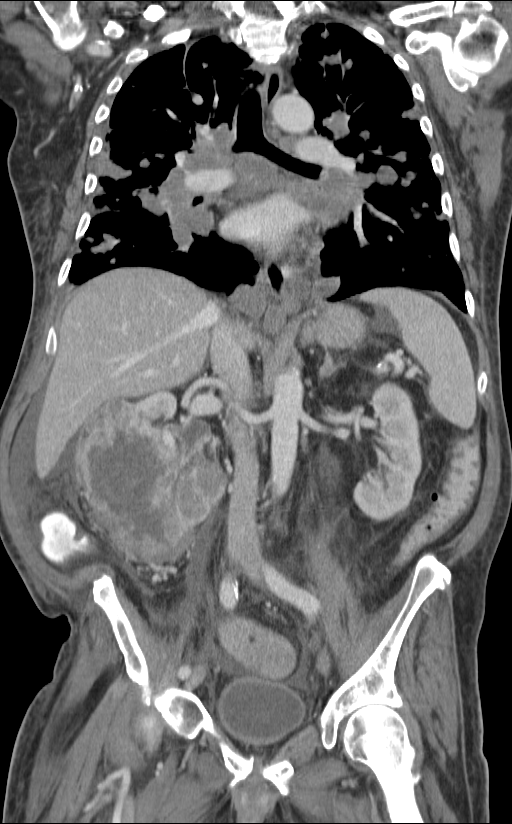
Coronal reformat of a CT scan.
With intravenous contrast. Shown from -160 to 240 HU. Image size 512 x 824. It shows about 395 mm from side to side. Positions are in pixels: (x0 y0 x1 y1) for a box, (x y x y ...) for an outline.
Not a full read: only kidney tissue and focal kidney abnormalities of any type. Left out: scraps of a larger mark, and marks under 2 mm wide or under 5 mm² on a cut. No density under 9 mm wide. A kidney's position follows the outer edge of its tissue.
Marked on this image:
Right kidney tissue: outline (158 391 170 391 174 395 176 401 176 409 174 415 172 417 163 416 157 420 152 418 146 412 141 412 139 410 134 409 137 404 145 398 155 394). Left kidney tissue: (352 382 424 523).
135 by 117 mm focal abnormality of the right kidney, outline (114 397 122 397 132 403 136 410 147 412 150 414 154 419 150 421 150 423 163 432 170 432 170 434 175 440 176 447 178 449 186 449 186 456 190 461 206 459 213 464 217 465 228 479 224 486 221 497 221 507 215 511 203 524 204 525 210 525 212 527 213 529 211 534 206 538 196 541 195 544 184 554 184 556 173 562 164 562 161 564 142 564 137 562 136 560 140 559 139 558 136 558 130 554 126 554 118 550 121 546 120 545 112 544 114 541 107 531 99 531 96 525 88 523 86 520 81 519 82 514 85 512 85 509 83 507 88 501 84 497 85 491 82 486 83 480 81 478 77 478 79 472 74 468 74 462 72 460 75 454 74 449 77 448 78 445 76 441 82 434 82 427 89 420 87 418 96 416 96 412 102 404 105 401); mean about 45 HU, darker than the nearby kidney tissue (about 75 HU).
No focal abnormality is marked in the left kidney on this image.